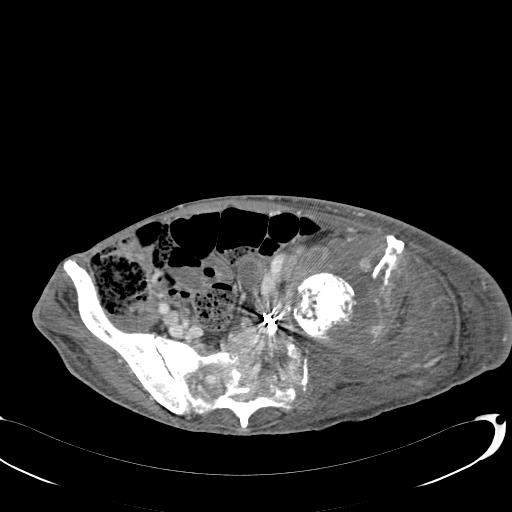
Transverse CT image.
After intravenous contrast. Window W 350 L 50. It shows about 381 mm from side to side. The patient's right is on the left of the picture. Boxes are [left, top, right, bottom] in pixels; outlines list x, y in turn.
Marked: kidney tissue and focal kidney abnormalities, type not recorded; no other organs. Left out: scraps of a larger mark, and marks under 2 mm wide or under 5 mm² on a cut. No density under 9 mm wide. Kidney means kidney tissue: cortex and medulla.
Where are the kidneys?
The slice lies below the level of the kidney, by about 6 cm; no kidney tissue is cut.
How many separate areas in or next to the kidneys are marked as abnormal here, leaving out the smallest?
None.